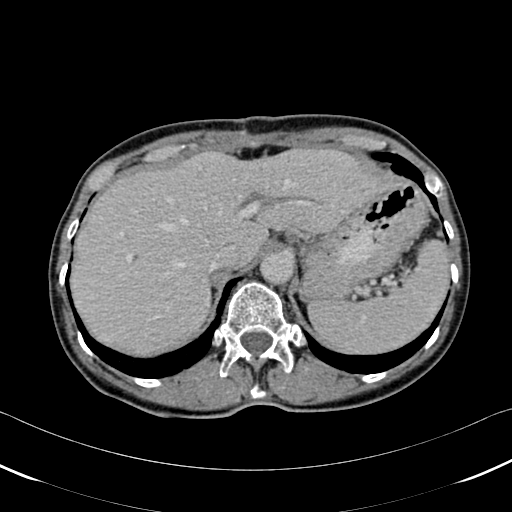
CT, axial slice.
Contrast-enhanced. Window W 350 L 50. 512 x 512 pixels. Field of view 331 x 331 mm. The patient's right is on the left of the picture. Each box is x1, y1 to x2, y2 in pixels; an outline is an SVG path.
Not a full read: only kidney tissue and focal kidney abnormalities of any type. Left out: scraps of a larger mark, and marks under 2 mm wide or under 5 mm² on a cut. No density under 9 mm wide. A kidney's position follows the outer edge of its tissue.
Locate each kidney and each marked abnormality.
This slice is less than 3 cm above the level of the kidneys and shows no kidney.